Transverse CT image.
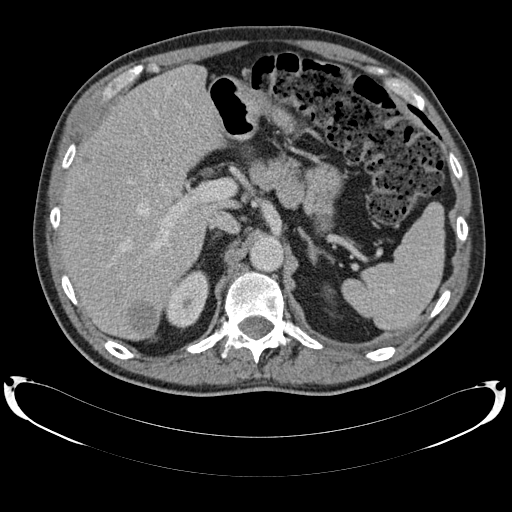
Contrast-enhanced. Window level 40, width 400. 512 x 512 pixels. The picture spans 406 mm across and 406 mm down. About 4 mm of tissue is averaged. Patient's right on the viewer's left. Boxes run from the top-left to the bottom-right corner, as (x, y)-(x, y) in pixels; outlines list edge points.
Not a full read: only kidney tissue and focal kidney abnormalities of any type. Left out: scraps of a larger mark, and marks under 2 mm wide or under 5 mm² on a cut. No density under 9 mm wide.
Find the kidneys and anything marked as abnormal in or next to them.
Right kidney (165, 270)-(210, 330), at the level of its upper third. This cut lies at the very end of the left kidney.
No focal abnormality is marked in the right kidney on this image.